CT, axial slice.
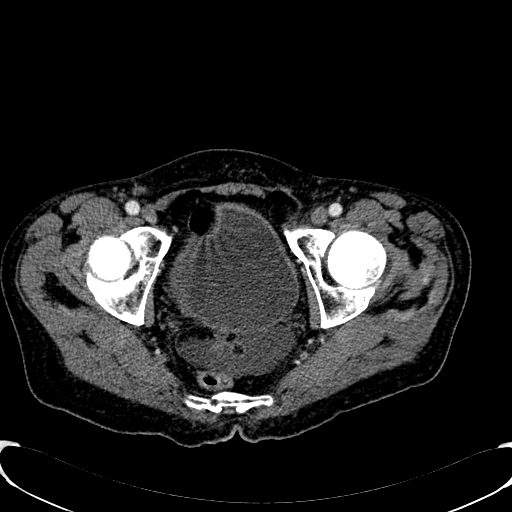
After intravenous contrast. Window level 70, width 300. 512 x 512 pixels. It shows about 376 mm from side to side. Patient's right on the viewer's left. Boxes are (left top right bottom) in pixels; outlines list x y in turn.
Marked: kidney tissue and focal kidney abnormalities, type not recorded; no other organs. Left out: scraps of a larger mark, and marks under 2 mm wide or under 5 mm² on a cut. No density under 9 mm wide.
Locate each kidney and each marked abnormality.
The slice lies below the level of the kidneys, by about 15 cm; no kidney tissue is cut.